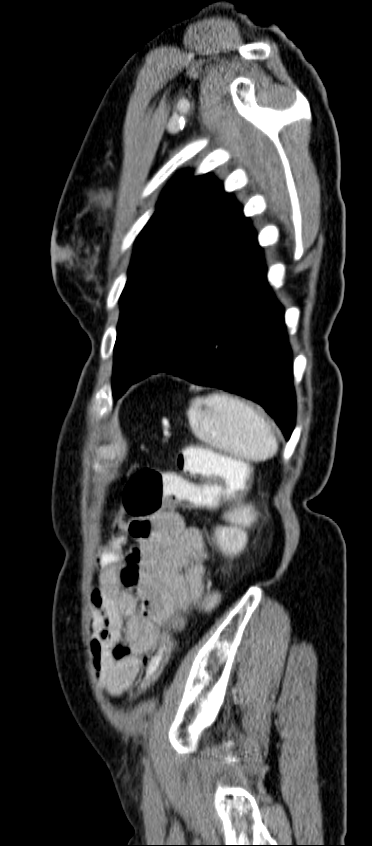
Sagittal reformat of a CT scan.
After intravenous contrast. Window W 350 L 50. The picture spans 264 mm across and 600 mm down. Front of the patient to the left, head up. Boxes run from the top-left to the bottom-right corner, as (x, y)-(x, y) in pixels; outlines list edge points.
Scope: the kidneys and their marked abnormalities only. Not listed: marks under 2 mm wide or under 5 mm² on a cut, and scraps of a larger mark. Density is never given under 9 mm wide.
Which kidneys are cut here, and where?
The left renal parenchyma is at (212, 503)-(259, 559).
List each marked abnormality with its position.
No focal lesion is recorded in the left kidney on this cut.